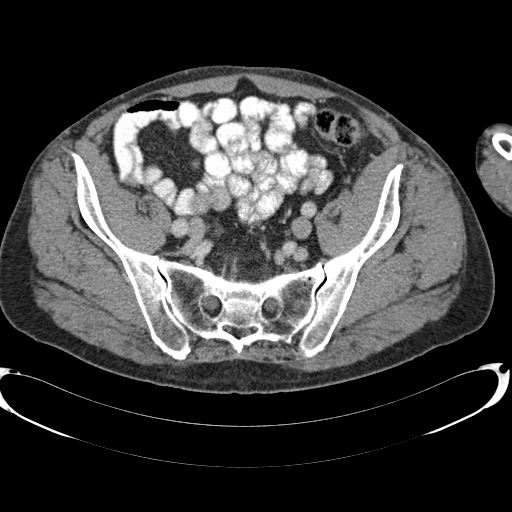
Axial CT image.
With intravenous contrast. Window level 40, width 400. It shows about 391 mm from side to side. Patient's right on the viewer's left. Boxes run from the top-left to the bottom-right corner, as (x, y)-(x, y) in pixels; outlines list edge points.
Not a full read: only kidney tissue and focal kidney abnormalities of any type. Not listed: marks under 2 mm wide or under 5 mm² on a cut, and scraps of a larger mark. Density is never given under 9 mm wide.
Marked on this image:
This slice is roughly 9 cm below the level of the kidneys and shows no kidney.